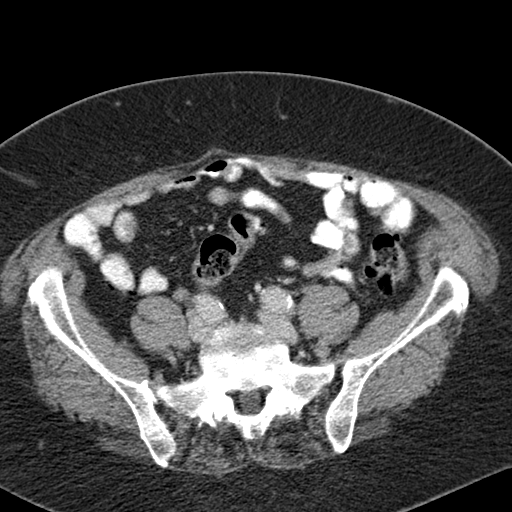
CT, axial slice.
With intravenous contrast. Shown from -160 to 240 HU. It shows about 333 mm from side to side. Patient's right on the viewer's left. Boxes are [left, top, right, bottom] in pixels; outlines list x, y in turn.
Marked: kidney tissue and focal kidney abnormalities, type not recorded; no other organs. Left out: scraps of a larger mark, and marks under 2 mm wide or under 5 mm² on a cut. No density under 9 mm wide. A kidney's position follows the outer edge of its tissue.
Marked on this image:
The slice lies below the level of the kidneys, by roughly 6 cm; no kidney tissue is cut.